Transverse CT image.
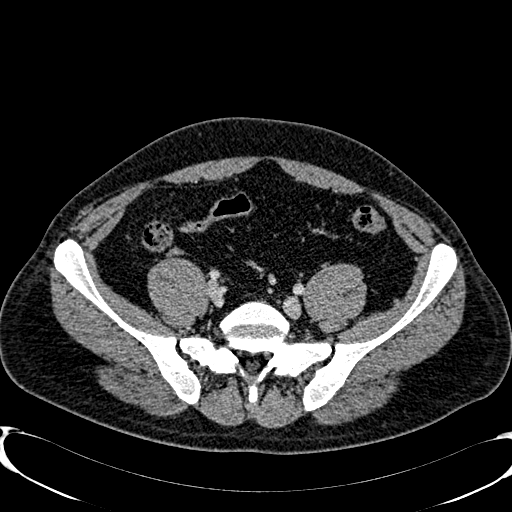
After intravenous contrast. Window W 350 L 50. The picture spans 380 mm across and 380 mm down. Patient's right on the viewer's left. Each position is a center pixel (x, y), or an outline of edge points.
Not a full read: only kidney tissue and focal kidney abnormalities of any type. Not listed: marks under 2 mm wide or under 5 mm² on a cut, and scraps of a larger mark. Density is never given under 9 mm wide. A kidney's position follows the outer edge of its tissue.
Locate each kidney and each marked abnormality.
The slice lies below the level of the kidneys, by about 12 cm; no kidney tissue is cut.